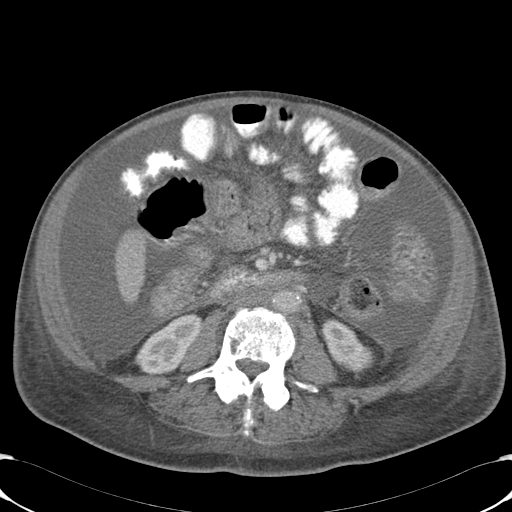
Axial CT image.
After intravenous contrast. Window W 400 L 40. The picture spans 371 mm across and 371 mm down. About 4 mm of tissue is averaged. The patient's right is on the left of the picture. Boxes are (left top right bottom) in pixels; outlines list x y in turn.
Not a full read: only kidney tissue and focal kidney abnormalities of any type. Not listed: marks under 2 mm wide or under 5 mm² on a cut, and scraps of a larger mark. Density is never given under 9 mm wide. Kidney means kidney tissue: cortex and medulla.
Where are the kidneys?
The right renal parenchyma is at (135 313 203 376), at the level of its lower pole. Left kidney tissue: (323 319 373 371), cut through its lower pole.
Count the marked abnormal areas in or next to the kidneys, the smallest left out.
None.
No focal lesion is recorded in either kidney on this cut.